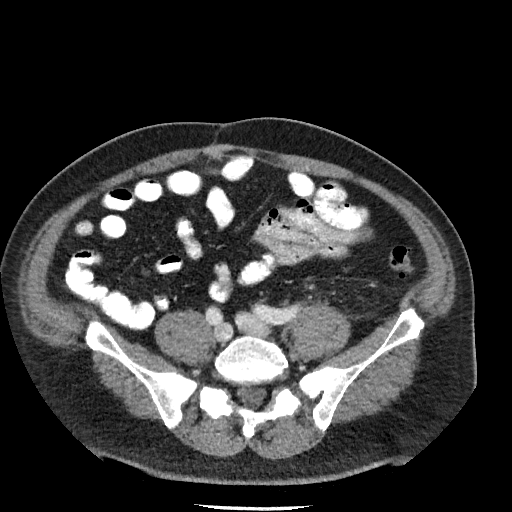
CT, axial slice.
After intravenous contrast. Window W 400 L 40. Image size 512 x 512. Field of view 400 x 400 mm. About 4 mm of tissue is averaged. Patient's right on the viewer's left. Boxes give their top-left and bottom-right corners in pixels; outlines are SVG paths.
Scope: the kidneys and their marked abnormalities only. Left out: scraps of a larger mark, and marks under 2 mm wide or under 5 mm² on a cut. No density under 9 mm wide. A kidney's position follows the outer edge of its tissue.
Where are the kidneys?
The slice lies below the level of the kidney, by roughly 4 cm; no kidney tissue is cut.
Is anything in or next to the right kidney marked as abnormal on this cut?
No.
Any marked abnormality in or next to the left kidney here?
No.